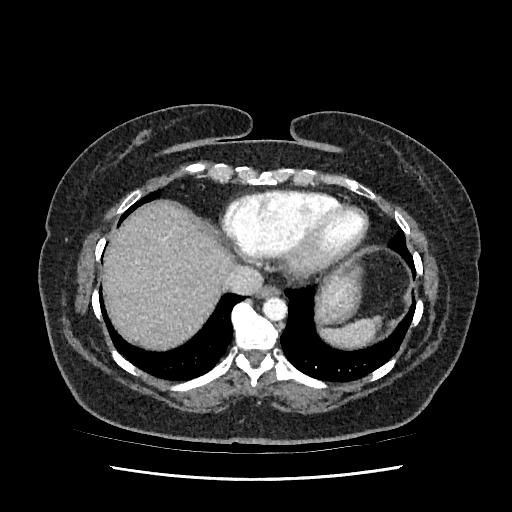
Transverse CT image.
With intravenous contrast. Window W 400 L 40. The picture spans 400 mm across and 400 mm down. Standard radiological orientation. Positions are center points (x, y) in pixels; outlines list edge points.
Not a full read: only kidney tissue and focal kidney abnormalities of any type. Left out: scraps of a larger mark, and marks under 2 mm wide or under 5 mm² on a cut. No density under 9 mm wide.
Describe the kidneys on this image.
The slice lies above the level of the kidneys, by about 6 cm; no kidney tissue is cut.